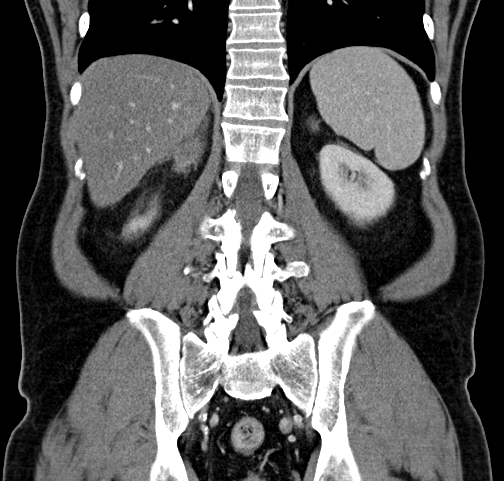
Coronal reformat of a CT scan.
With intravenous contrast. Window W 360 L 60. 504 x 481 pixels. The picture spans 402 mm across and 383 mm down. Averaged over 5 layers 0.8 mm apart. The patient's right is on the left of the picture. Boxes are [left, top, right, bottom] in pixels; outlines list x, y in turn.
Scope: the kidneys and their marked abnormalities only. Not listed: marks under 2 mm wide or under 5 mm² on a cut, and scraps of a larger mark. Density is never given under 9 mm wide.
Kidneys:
The right renal parenchyma is at [126, 218, 150, 233]. Left kidney tissue: outline [328, 144, 337, 144, 363, 155, 376, 165, 384, 175, 386, 175, 392, 180, 394, 185, 392, 188, 394, 198, 390, 204, 388, 211, 385, 214, 378, 216, 374, 220, 360, 220, 354, 216, 347, 214, 331, 197, 325, 187, 320, 167, 321, 151].
No focal abnormality is recorded in either kidney on this cut.